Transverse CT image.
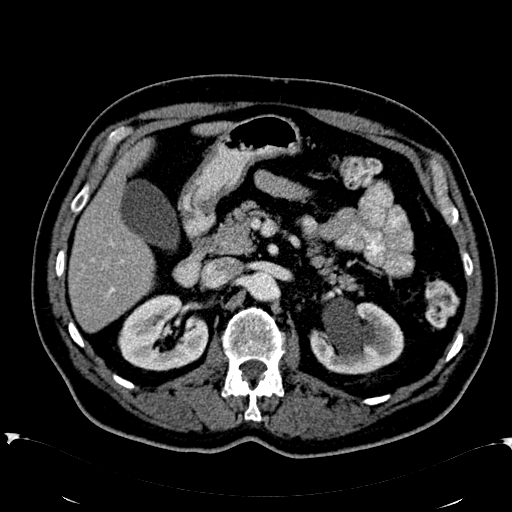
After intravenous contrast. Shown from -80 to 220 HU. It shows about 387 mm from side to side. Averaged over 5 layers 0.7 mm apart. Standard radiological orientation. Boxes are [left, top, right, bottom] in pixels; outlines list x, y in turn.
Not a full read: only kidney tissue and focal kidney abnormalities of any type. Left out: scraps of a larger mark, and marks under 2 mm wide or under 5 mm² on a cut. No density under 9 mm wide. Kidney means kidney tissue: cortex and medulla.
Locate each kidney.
The right renal parenchyma is at [116, 293, 210, 372]; the slice crosses its interpolar region. Left kidney [310, 301, 405, 376]; the slice crosses its interpolar region.
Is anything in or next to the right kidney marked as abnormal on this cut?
No. The right kidney shows no marked abnormality here.
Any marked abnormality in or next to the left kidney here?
No. The left kidney shows no marked abnormality here.